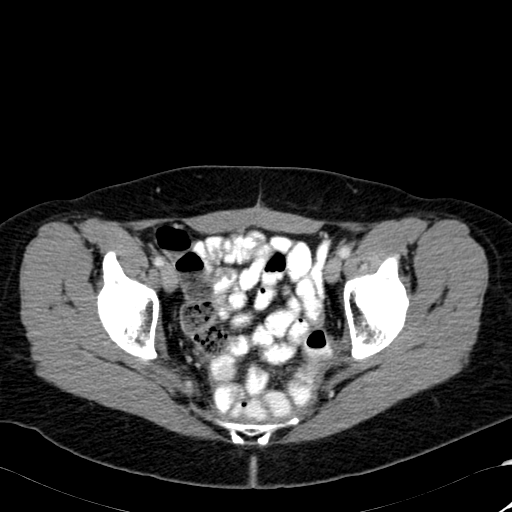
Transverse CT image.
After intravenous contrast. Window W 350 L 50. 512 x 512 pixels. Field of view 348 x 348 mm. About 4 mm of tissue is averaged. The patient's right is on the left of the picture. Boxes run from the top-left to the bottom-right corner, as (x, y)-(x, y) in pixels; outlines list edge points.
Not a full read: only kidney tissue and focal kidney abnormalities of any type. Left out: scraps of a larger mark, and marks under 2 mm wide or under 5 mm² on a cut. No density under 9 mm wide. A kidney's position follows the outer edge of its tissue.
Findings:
This slice is about 11 cm below the level of the kidneys and shows no kidney.